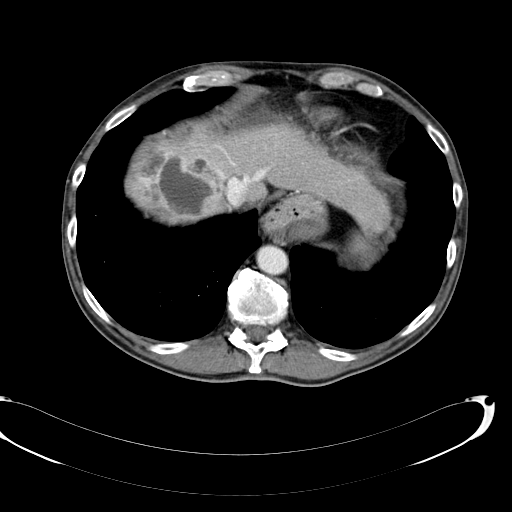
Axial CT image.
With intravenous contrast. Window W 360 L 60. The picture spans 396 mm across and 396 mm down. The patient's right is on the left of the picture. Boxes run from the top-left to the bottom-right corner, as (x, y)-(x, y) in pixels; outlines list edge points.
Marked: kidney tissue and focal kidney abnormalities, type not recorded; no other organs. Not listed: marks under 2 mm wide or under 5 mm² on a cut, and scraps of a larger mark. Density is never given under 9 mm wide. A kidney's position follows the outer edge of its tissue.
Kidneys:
This slice is about 3 cm above the level of the kidney and shows no kidney.